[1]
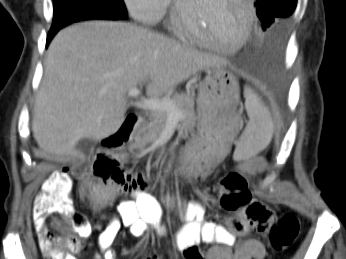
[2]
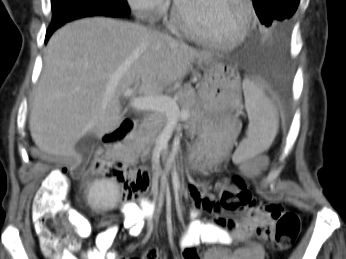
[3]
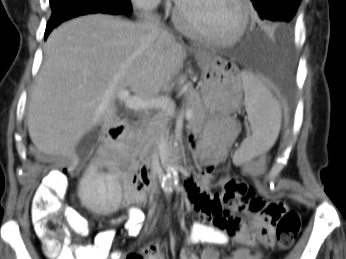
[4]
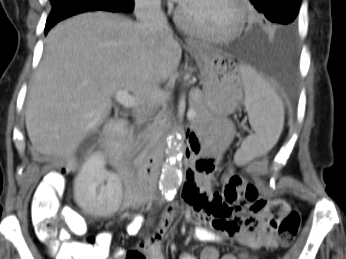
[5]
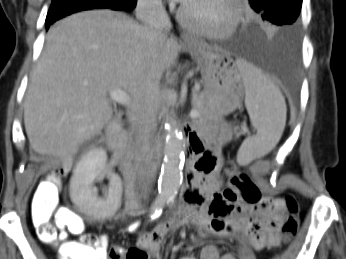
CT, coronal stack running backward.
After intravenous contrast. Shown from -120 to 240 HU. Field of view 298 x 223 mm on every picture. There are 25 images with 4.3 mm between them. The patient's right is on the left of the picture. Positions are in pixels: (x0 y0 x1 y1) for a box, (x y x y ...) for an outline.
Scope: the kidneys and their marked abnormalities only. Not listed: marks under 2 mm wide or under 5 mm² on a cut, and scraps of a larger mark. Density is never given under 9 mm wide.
Right kidney: first seen on image 1. On image 5, right kidney (67 146 125 223). No focal abnormality is marked on images 1 to 5.
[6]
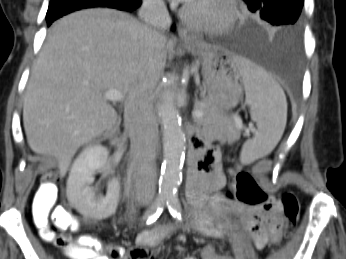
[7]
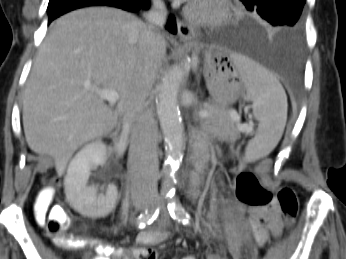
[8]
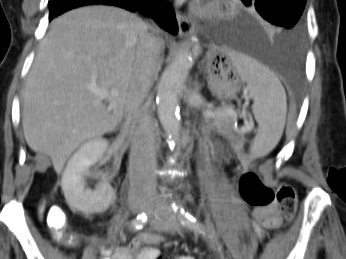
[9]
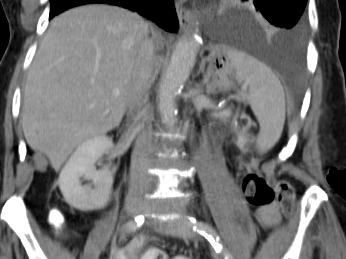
The left kidney comes into view on image 9. On image 9, right kidney (56 134 116 213) and left kidney (235 134 252 151). No focal abnormality is marked on images 6 to 9.
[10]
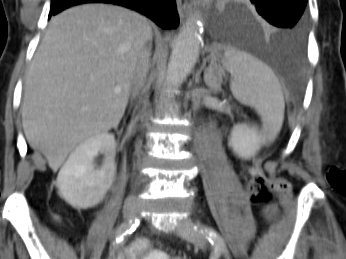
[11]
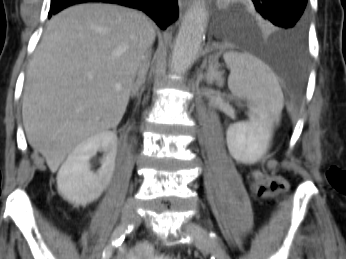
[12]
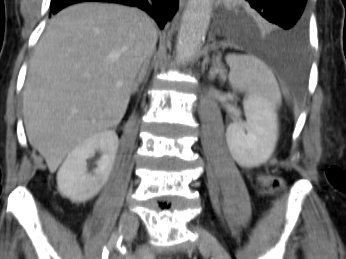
Image 12: right kidney (54 129 121 205) and left kidney (224 94 281 169).
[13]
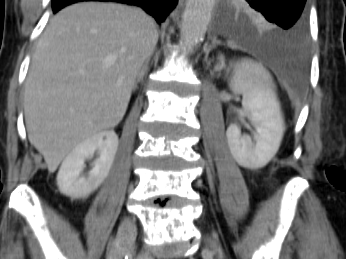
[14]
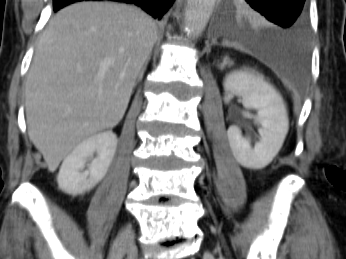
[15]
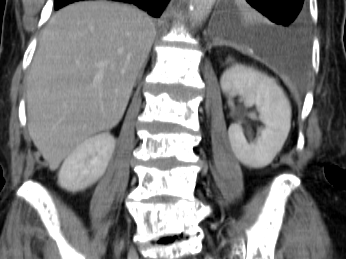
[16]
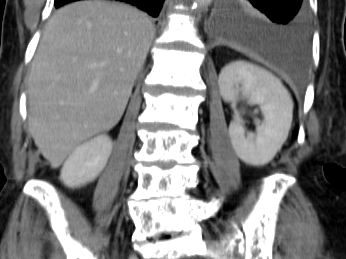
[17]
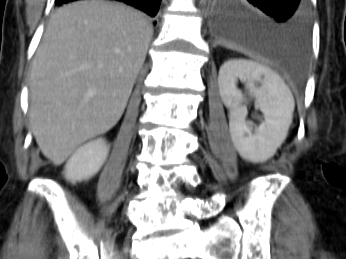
Image 16: right kidney (58 132 116 191) and left kidney (216 59 295 168). Focal abnormality of the right kidney, seen on image 13, (102 135 107 141); smaller than 5 mm in this plane. Focal abnormality of the left kidney, seen on image 17, (244 131 249 138); under 5 mm on this cut. A further focal abnormality on the left goes on past image 17.
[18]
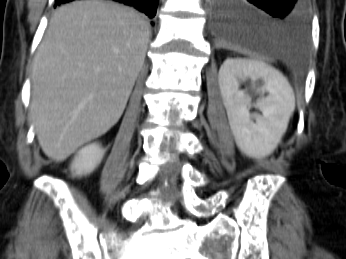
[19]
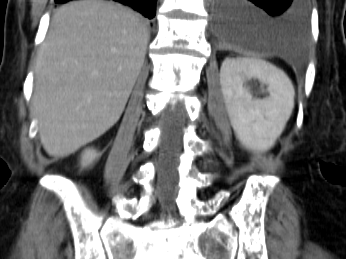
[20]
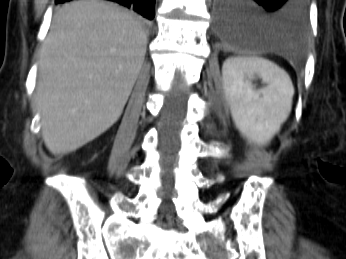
Image 18: right kidney (68 140 107 179) and left kidney (216 55 297 159). Focal abnormality of the left kidney, at the junction of the interpolar region and upper pole, 9 by 9 mm, on images 17 to 18, widest on image 18 at (253 77 266 89). Focal abnormality of the left kidney, anteromedial upper pole, seen from image 18 to 19; on image 18 it is at (228 55 237 60). The right kidney ends on image 19.
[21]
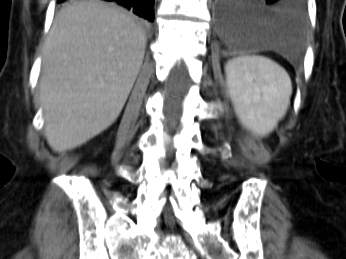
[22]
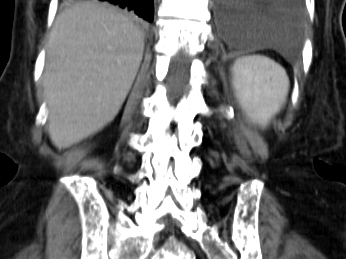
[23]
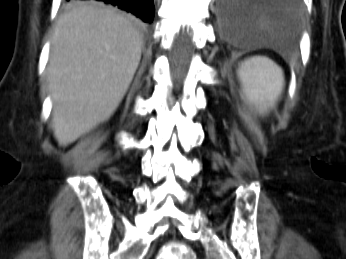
On image 22, left kidney (228 52 291 131). No focal abnormality is marked on images 21 to 23.
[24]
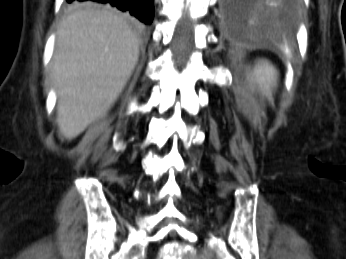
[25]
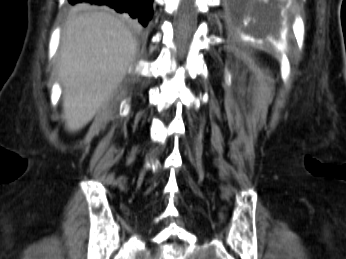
No focal abnormality is marked on images 24 to 25. The left kidney ends on image 24.
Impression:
The right kidney has about 120 mL of tissue and one marked focal abnormality.
Left kidney: about 10.5 cm long, about 170 mL of kidney tissue, three marked focal abnormalities.